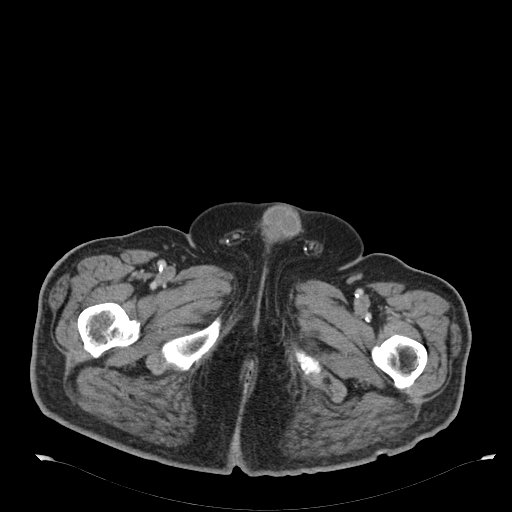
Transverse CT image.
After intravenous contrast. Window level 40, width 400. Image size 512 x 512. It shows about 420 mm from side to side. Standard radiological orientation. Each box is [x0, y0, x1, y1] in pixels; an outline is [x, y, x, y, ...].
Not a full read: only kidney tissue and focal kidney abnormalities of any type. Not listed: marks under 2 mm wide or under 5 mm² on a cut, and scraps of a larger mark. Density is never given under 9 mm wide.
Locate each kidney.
The slice lies below the level of the kidneys, by about 27 cm; no kidney tissue is cut.
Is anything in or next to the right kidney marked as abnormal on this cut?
No.
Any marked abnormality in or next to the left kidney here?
No.